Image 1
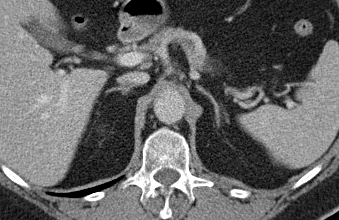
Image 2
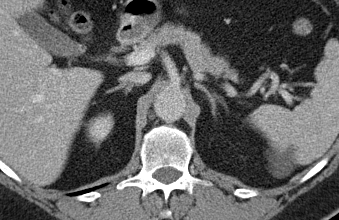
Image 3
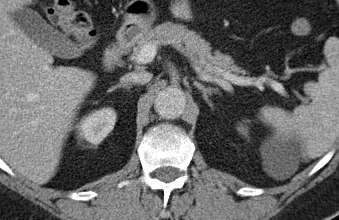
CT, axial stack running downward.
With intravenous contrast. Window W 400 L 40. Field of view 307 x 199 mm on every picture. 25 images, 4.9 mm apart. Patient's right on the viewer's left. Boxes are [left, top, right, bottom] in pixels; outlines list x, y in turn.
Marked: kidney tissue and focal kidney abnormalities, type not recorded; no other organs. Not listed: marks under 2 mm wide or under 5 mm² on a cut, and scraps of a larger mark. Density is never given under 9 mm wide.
The right kidney comes into view on image 2. Image 3: right kidney [76, 106, 118, 146]. A focal lesion on the left continues beyond image 3.
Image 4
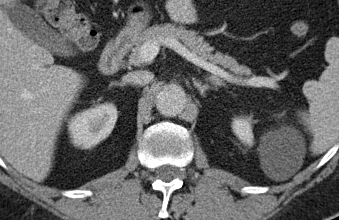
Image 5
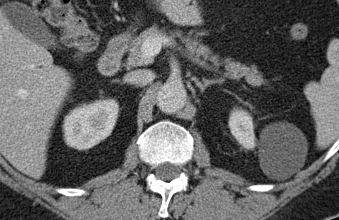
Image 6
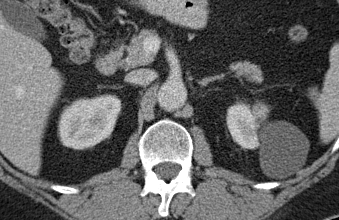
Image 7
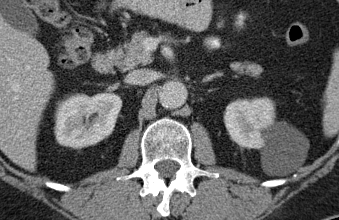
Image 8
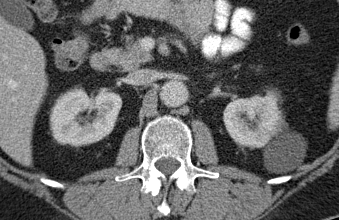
The left kidney comes into view on image 4. Image 4: right kidney [67, 102, 119, 151] and left kidney [230, 114, 256, 147]. The left kidney shows a focal lesion that goes on past image 8.
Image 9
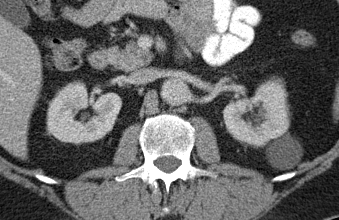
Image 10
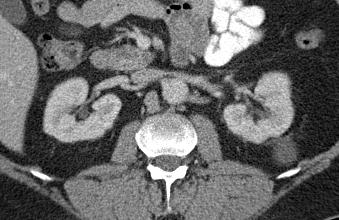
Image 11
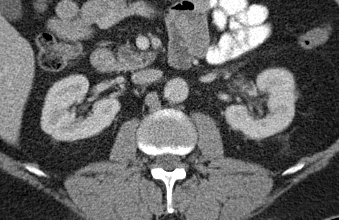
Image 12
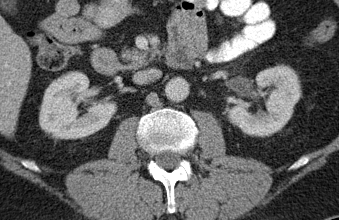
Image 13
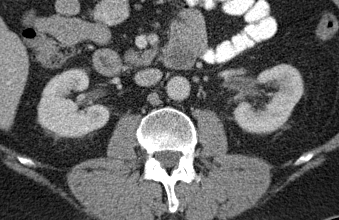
Image 10: right kidney [42, 76, 123, 144] and left kidney outline [269, 72, 280, 72, 288, 78, 290, 82, 291, 99, 294, 106, 294, 117, 288, 129, 280, 137, 269, 137, 266, 141, 257, 144, 233, 133, 228, 127, 227, 122, 223, 118, 223, 112, 231, 104, 245, 104, 248, 108, 246, 113, 248, 116, 252, 118, 254, 122, 256, 123, 265, 116, 268, 116, 270, 113, 264, 106, 263, 100, 258, 96, 256, 87, 259, 78]. Focal lesion of the left kidney, 53 by 46 mm, on images 2 to 10, widest on image 6 at outline [273, 121, 283, 121, 295, 126, 304, 134, 309, 143, 305, 163, 301, 167, 301, 170, 298, 173, 294, 173, 283, 179, 267, 176, 261, 168, 260, 162, 261, 150, 259, 144, 261, 143, 261, 141, 259, 133, 263, 126]; mean about 0 HU, near water density.
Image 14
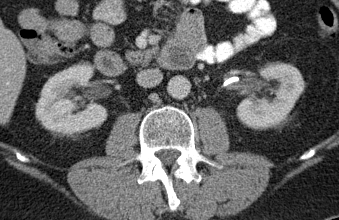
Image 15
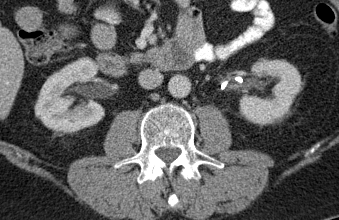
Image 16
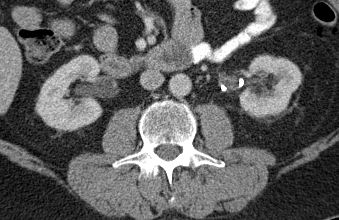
On image 14, right kidney [34, 61, 110, 137] and left kidney [235, 60, 307, 131]. Images 14 to 16: no focal lesion recorded.
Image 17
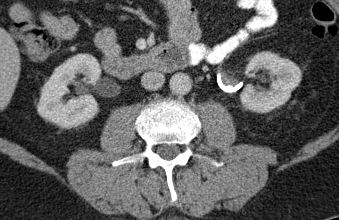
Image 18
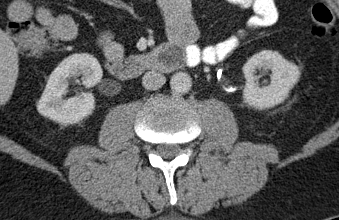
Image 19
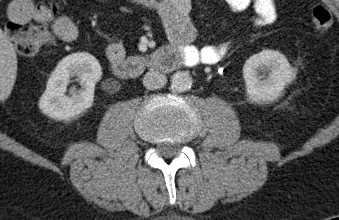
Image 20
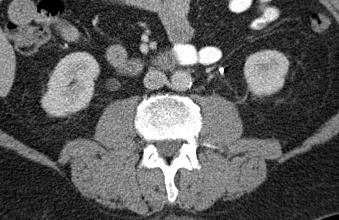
Image 19: right kidney [37, 49, 104, 123] and left kidney [241, 48, 297, 104]. No focal lesion is marked on images 17 to 20.
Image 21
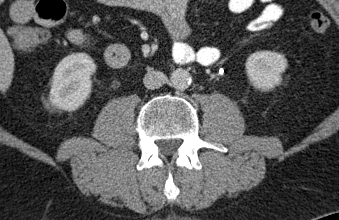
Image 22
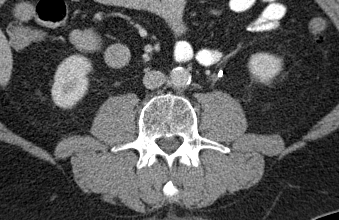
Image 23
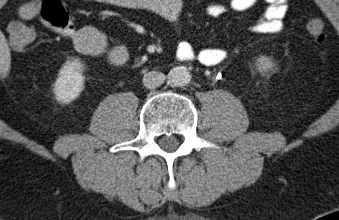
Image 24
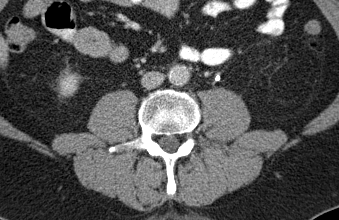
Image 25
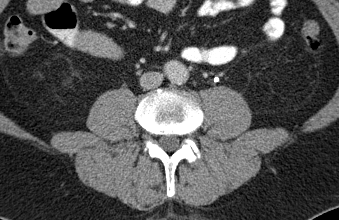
Image 24: right kidney [57, 72, 79, 98]. No focal lesion is marked on images 21 to 25. The left kidney ends on image 23. The right kidney ends on image 24.
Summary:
The right kidney measures about 13 cm from pole to pole (tissue volume about 210 mL), with no marked focal lesions.
The left kidney has about 150 mL of tissue and one marked focal lesion.